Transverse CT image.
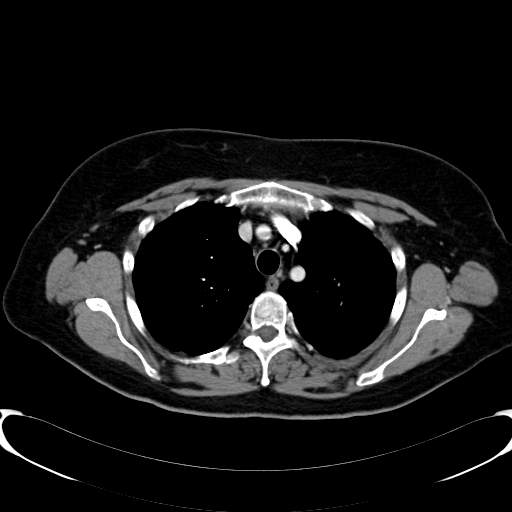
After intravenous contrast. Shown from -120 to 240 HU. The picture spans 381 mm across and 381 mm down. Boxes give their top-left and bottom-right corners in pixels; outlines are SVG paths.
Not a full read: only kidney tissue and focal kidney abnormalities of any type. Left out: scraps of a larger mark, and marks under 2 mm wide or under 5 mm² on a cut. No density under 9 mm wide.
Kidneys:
The slice lies above the level of the kidneys, by roughly 23 cm; no kidney tissue is cut.